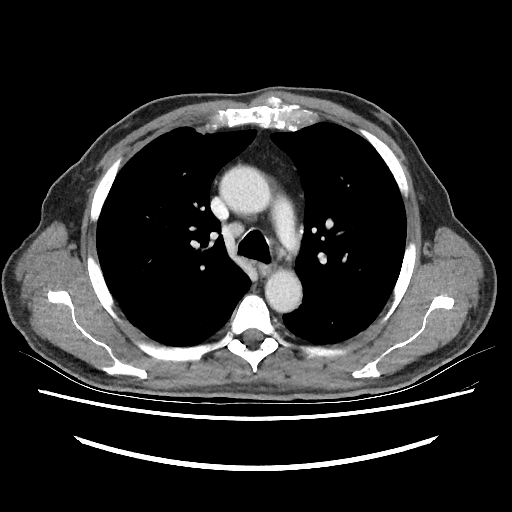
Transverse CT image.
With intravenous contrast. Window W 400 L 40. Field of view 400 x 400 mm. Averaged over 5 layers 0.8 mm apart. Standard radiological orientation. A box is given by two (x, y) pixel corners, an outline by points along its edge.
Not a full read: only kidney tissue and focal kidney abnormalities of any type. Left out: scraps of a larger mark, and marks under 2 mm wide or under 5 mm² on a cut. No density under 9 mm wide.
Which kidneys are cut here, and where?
This slice is about 15 cm above the level of the kidneys and shows no kidney.
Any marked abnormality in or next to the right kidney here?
No.
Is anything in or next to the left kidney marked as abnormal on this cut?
No.